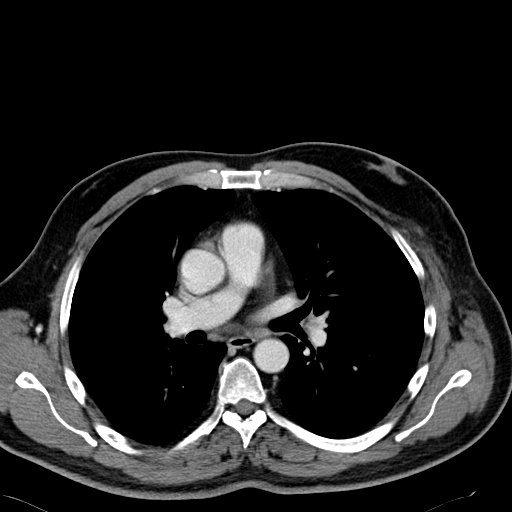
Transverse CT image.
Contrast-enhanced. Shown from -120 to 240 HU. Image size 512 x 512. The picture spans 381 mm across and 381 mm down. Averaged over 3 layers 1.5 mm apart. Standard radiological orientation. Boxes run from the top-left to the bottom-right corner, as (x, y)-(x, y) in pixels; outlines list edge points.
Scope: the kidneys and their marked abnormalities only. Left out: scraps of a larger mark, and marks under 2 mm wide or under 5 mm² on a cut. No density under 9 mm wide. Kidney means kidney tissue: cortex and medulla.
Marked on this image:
The slice lies above the level of the kidneys, by about 15 cm; no kidney tissue is cut.